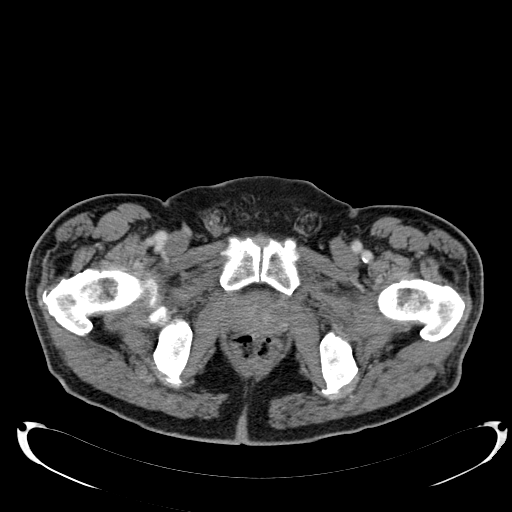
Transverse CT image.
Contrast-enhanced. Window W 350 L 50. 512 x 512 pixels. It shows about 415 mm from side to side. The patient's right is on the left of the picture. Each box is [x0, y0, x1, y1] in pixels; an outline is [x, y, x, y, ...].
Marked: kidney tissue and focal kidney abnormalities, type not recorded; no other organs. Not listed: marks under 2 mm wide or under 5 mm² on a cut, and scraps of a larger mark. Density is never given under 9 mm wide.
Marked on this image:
No kidney is on this slice, which lies roughly 19 cm below the level of the kidneys.